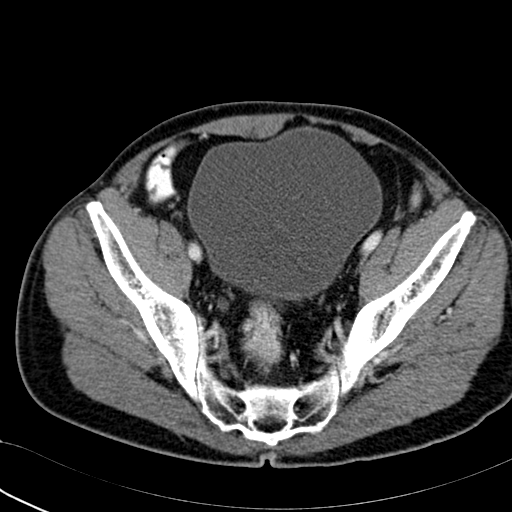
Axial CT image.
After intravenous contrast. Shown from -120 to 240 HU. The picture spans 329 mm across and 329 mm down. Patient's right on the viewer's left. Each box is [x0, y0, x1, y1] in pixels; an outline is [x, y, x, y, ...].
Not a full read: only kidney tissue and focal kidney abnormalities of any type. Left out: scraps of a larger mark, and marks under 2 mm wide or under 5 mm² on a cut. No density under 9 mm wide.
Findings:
This slice is roughly 12 cm below the level of the kidney and shows no kidney.